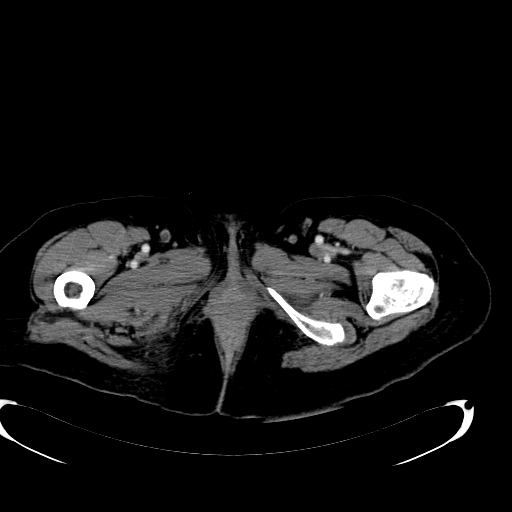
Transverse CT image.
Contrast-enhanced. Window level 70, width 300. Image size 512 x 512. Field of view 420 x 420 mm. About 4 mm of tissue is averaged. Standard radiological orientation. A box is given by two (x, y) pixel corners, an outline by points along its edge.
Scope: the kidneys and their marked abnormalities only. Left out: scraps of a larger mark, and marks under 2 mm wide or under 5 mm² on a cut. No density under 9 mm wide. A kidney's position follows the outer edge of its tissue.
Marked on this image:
No kidney is on this slice, which lies about 24 cm below the level of the kidneys.